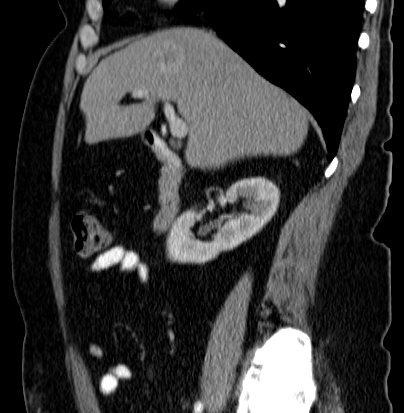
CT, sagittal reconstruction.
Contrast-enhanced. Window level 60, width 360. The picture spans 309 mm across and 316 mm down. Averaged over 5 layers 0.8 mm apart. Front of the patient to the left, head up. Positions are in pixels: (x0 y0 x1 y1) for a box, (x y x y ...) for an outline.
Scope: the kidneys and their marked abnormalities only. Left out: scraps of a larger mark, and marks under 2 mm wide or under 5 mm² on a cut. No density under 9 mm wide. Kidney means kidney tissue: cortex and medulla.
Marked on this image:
Right kidney tissue: outline (259 177 265 178 273 182 279 190 278 208 267 225 242 244 232 249 221 252 217 257 211 259 206 263 190 263 174 261 171 259 169 256 167 243 170 232 179 215 186 210 196 212 197 218 191 228 191 237 193 239 204 242 211 241 228 219 232 217 237 217 250 209 252 202 251 198 230 198 227 193 228 188 239 180).
No focal abnormality is marked in the right kidney on this image.